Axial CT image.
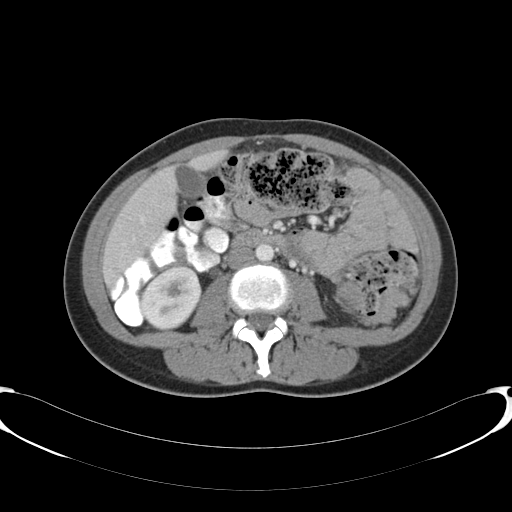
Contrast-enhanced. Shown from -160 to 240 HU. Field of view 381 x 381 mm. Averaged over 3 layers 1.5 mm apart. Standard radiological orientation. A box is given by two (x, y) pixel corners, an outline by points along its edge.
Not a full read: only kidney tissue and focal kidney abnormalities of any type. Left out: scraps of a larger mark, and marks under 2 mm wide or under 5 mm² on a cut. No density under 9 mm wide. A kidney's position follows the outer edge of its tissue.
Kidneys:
Right kidney (139, 266)-(203, 331); the slice crosses its lower third. On the left, this cut meets only the lesion; it joins the kidney tissue on other slices.
Lesion of the left kidney, 19 mm, at (337, 282)-(364, 304).
The right kidney shows no marked lesion here.